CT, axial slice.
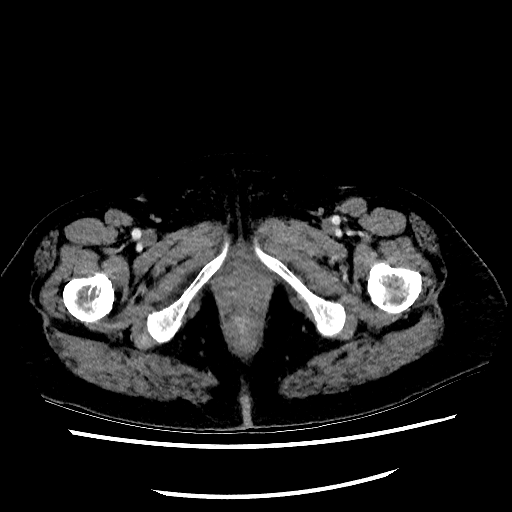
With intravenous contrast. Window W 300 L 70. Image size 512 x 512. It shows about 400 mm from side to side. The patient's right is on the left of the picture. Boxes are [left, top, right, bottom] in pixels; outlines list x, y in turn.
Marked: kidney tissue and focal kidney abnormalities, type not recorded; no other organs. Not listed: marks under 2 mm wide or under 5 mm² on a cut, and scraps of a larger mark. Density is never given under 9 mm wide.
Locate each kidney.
No kidney is on this slice, which lies roughly 18 cm below the level of the kidneys.
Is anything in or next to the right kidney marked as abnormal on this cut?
No.
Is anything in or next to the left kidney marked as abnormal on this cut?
No.